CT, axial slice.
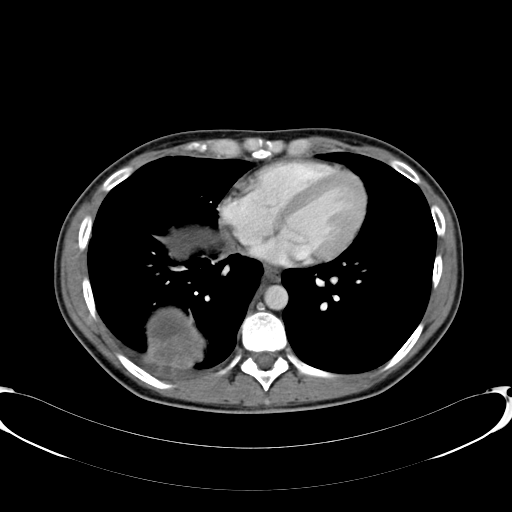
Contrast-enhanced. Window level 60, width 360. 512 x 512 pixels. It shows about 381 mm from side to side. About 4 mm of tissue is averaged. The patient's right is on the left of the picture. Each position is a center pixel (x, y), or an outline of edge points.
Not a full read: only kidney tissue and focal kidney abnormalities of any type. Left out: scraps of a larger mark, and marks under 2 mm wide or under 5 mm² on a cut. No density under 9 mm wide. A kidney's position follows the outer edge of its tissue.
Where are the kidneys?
This slice is about 8 cm above the level of the kidneys and shows no kidney.
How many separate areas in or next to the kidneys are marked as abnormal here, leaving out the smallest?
None.